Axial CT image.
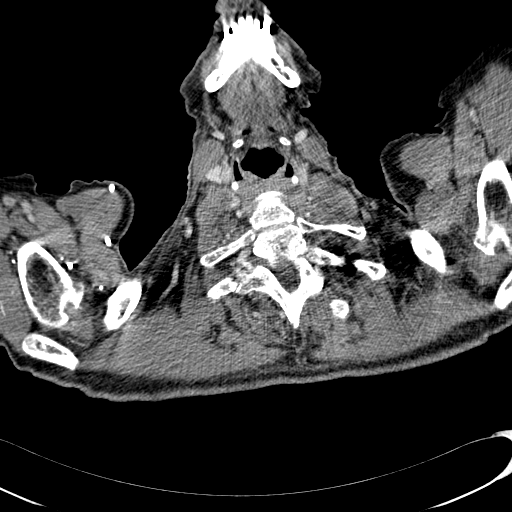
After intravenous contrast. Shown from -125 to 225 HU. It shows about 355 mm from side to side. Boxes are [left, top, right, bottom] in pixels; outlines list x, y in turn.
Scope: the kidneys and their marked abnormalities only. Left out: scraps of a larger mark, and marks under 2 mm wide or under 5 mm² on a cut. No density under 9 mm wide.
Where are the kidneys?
No kidney is on this slice, which lies roughly 27 cm above the level of the kidneys.
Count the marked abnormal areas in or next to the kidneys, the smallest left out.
None.